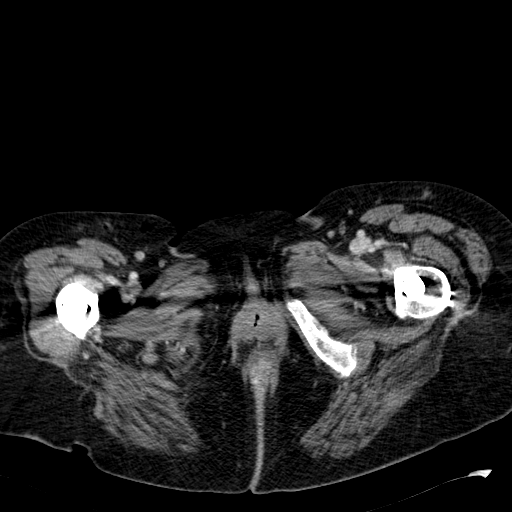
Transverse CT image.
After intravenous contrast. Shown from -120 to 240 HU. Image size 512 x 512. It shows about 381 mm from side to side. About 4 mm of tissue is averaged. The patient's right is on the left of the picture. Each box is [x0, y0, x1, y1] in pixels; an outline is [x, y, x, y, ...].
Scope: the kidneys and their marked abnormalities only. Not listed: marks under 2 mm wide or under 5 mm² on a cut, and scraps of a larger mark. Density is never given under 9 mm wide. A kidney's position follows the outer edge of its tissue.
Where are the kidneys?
This slice is about 20 cm below the level of the kidneys and shows no kidney.
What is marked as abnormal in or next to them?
None.